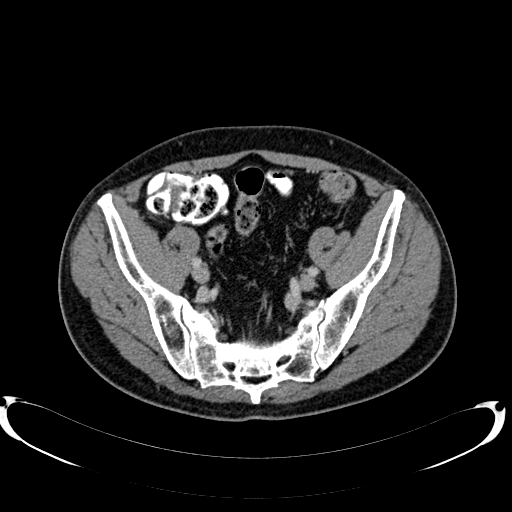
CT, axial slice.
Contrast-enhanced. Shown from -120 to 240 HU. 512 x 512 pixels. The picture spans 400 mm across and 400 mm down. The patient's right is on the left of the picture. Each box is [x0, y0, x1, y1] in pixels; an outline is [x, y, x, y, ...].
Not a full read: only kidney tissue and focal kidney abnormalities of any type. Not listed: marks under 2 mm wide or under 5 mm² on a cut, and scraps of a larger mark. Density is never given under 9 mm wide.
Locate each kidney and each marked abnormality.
The slice lies below the level of the kidneys, by roughly 10 cm; no kidney tissue is cut.